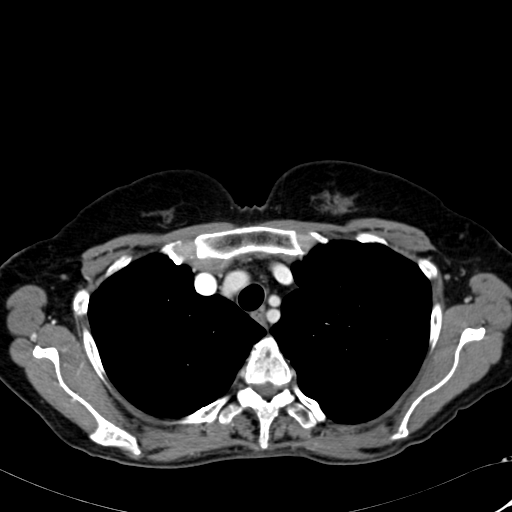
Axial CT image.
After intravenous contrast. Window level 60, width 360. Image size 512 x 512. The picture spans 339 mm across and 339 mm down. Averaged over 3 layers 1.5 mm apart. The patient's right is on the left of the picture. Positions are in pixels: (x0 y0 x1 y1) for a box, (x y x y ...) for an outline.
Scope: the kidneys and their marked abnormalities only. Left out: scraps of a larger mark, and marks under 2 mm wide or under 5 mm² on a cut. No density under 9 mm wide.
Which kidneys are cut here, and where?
This slice is about 22 cm above the level of the kidney and shows no kidney.
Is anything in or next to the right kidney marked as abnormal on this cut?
No.
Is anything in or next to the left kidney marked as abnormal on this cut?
No.